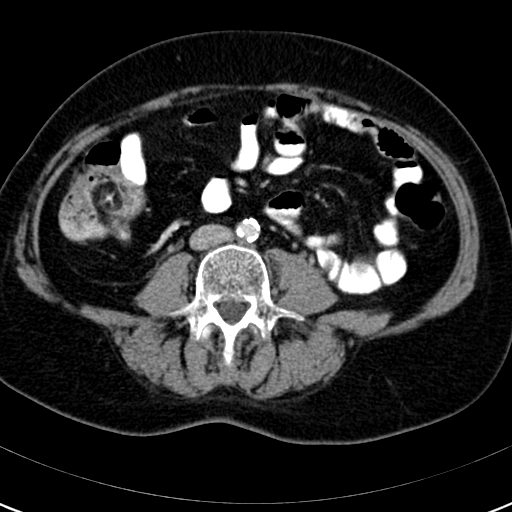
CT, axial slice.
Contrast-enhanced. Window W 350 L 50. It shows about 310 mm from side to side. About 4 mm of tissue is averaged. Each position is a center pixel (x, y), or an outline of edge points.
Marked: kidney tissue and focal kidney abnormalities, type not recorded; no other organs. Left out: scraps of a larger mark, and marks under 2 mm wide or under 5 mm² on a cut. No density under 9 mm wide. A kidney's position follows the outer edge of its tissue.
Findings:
This slice is about 3 cm below the level of the kidneys and shows no kidney.